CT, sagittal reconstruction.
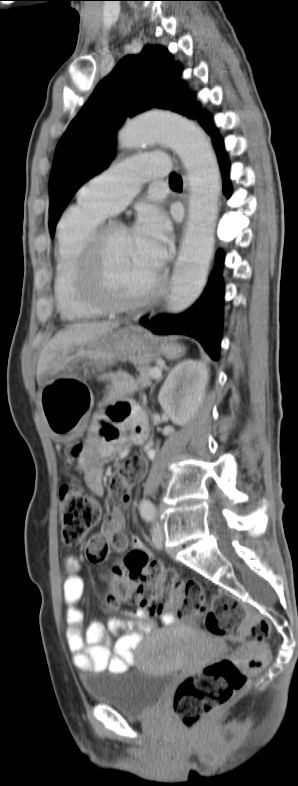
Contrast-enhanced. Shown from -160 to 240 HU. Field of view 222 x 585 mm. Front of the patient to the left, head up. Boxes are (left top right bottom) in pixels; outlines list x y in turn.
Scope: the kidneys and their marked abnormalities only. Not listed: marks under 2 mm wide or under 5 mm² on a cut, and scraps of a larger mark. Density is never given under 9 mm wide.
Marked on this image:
Left kidney tissue: outline (185 359 206 362 209 365 210 377 207 390 195 412 192 421 188 425 181 426 176 424 166 415 158 401 158 397 160 389 169 373 177 363).
The left kidney shows no marked focal lesion here.